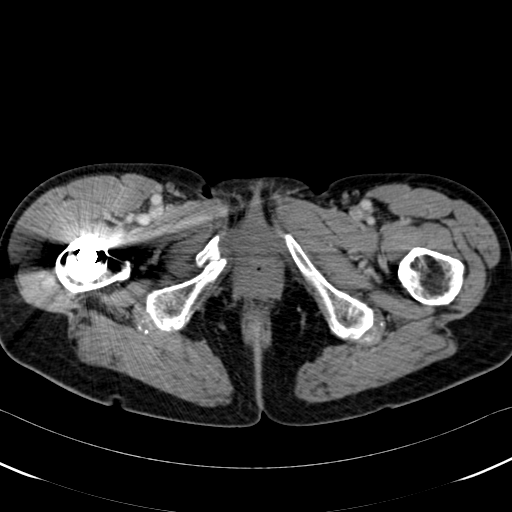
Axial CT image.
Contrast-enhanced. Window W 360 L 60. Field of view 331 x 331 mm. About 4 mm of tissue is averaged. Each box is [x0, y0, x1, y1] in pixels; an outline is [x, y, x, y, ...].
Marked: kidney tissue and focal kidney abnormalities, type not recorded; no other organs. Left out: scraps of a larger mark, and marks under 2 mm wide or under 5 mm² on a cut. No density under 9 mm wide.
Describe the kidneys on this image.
This slice is roughly 15 cm below the level of the kidneys and shows no kidney.